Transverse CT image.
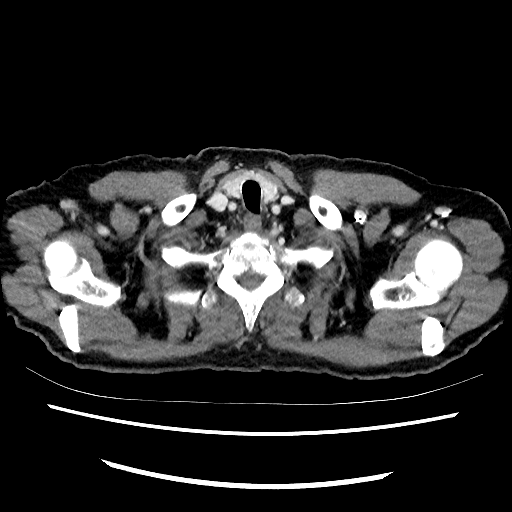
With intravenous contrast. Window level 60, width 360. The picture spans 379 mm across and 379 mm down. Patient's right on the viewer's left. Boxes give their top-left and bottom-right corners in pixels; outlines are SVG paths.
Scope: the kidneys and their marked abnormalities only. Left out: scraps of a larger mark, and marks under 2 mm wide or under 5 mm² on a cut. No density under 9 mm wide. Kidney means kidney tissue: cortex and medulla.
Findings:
This slice is roughly 28 cm above the level of the kidneys and shows no kidney.